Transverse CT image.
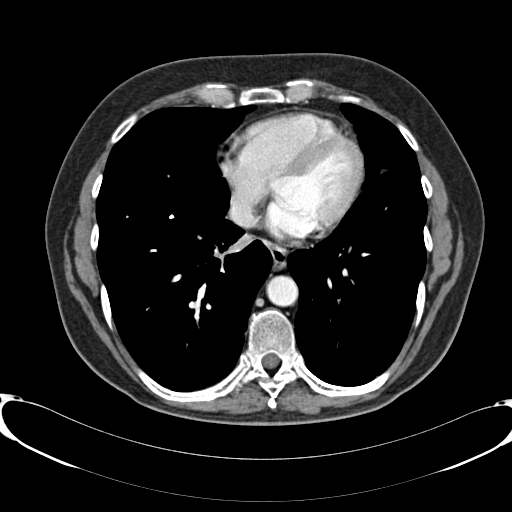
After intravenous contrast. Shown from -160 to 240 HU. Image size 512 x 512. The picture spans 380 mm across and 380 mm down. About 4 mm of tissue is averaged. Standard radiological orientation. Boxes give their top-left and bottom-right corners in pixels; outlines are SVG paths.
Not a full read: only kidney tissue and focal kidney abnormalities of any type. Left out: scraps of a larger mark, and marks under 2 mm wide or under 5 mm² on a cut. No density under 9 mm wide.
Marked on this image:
No kidney is on this slice, which lies roughly 12 cm above the level of the kidneys.